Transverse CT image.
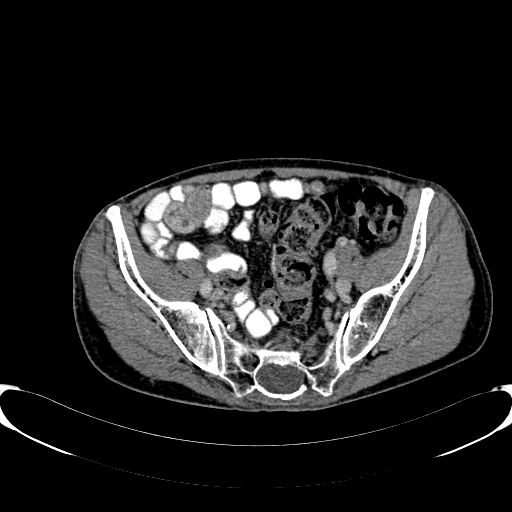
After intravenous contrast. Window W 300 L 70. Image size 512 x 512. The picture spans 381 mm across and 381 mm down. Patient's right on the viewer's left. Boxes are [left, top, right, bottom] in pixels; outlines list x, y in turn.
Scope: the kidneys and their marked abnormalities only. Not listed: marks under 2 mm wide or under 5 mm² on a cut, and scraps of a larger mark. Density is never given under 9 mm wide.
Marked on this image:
The slice lies below the level of the kidneys, by about 7 cm; no kidney tissue is cut.